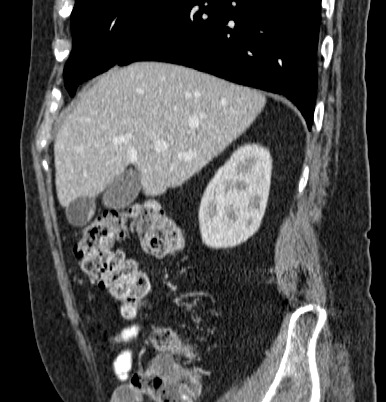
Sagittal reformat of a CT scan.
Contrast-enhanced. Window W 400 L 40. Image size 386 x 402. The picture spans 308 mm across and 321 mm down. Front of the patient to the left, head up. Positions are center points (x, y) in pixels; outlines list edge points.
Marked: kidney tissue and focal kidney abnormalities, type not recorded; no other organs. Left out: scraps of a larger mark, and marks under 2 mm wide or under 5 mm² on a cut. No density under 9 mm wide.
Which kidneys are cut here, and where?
Right kidney tissue: outline (244, 145) (259, 145) (263, 147) (269, 153) (270, 158) (272, 160) (272, 174) (270, 176) (270, 188) (268, 193) (267, 208) (265, 210) (264, 216) (257, 231) (244, 242) (237, 246) (223, 246) (221, 248) (207, 246) (202, 238) (202, 232) (200, 230) (199, 223) (199, 208) (200, 203) (202, 201) (202, 197) (209, 182) (218, 169) (223, 166) (233, 152).
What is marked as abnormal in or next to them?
No lesion is recorded in the right kidney on this cut.